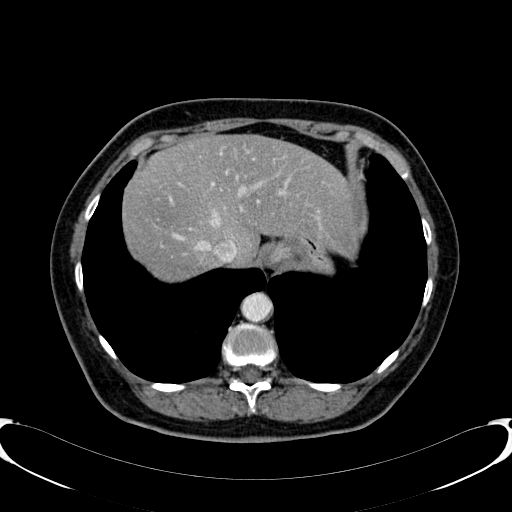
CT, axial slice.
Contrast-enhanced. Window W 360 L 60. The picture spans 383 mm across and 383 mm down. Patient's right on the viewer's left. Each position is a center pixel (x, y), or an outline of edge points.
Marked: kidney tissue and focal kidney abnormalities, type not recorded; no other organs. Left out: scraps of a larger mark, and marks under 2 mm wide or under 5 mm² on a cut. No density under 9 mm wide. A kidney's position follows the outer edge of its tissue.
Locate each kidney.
This slice is roughly 4 cm above the level of the kidneys and shows no kidney.
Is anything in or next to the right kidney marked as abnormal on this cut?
No.
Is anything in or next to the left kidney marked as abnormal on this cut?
No.